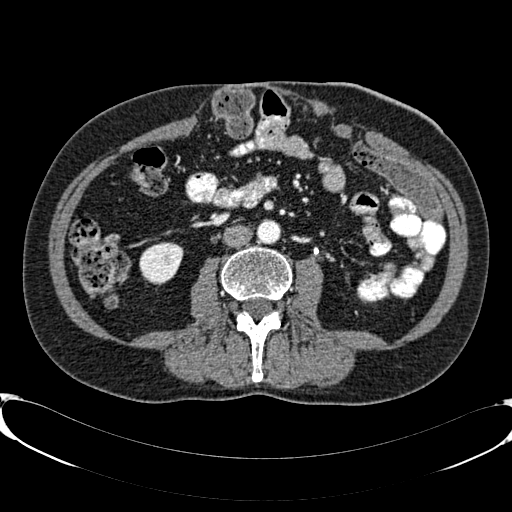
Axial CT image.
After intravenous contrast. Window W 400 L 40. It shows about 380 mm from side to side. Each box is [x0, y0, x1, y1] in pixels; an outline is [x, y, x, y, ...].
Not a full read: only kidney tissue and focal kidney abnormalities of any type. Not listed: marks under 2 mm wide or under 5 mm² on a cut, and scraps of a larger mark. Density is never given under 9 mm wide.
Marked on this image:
Right kidney tissue: outline [163, 243, 172, 243, 179, 245, 183, 249, 183, 257, 181, 264, 179, 265, 175, 275, 166, 283, 155, 284, 144, 276, 143, 272, 141, 271, 140, 261, 141, 256, 148, 248]; the slice crosses its lower third. The left kidney is not seen on this cut.
No abnormality is recorded in the right kidney on this cut.